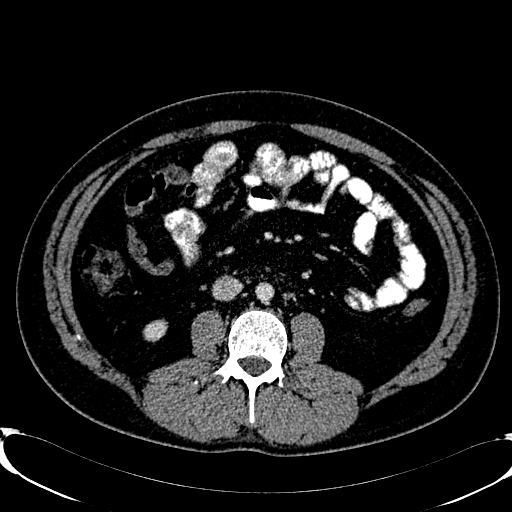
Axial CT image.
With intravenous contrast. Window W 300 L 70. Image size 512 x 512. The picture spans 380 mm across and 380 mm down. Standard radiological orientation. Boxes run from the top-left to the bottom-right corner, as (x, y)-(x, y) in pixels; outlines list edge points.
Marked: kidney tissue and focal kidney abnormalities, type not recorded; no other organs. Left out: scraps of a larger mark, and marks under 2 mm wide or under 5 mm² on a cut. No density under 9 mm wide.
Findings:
The right renal parenchyma is at (141, 317)-(170, 344); the slice crosses its lower pole. Left kidney (356, 336)-(367, 346).
No focal abnormality is recorded in either kidney on this cut.